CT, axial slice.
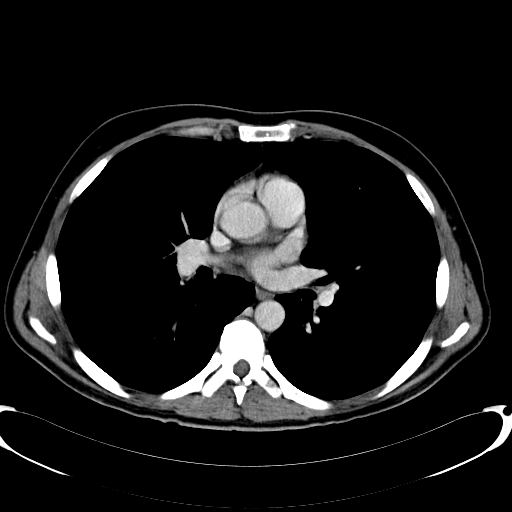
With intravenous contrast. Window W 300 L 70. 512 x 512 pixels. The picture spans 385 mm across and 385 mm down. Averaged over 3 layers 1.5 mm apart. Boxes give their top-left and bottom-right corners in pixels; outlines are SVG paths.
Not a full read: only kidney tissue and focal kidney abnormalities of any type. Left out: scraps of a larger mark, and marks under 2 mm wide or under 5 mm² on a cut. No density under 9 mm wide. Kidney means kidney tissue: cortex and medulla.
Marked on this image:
No kidney is on this slice, which lies roughly 15 cm above the level of the kidneys.